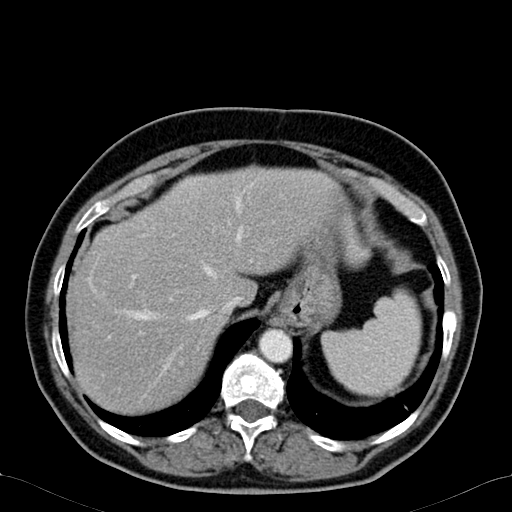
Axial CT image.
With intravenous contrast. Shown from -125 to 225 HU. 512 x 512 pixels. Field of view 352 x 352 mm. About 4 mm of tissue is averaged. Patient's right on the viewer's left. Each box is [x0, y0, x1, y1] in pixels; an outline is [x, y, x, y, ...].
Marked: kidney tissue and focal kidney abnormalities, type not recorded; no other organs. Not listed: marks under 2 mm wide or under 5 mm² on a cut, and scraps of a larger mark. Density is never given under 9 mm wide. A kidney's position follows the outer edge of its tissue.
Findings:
No kidney is on this slice, which lies roughly 4 cm above the level of the kidney.